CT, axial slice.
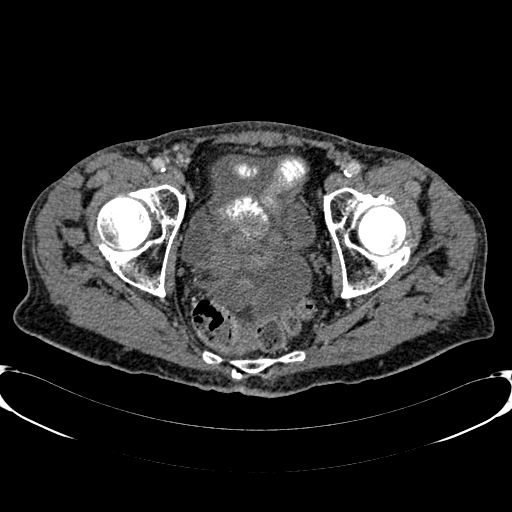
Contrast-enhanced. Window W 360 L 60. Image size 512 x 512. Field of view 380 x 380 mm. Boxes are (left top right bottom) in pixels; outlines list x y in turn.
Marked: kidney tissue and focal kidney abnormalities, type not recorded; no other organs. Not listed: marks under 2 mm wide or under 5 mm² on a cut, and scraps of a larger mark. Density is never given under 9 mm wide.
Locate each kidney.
No kidney is on this slice, which lies about 18 cm below the level of the kidneys.
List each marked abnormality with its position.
None.